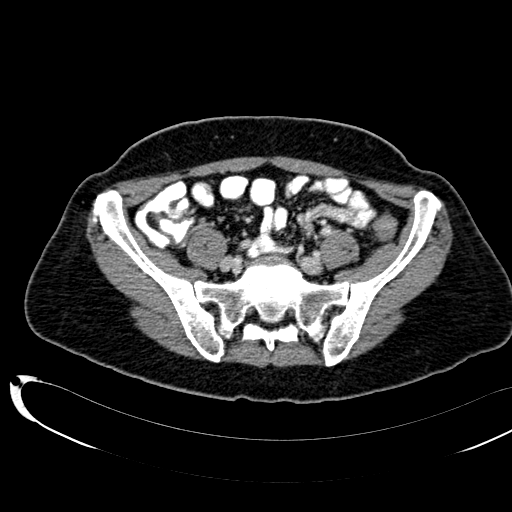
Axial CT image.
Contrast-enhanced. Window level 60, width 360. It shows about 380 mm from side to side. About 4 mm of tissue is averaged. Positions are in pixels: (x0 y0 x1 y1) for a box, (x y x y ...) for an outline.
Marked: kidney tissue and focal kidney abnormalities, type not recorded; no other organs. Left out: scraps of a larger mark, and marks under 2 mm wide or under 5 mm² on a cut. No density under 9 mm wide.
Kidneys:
This slice is about 7 cm below the level of the kidneys and shows no kidney.